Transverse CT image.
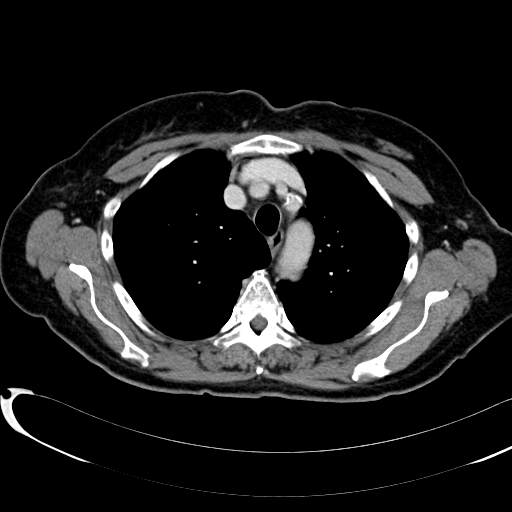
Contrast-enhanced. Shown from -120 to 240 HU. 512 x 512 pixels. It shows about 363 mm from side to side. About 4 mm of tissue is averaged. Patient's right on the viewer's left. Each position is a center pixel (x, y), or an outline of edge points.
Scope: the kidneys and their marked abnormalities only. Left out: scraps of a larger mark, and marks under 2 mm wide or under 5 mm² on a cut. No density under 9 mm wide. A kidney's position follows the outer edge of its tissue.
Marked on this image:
No kidney is on this slice, which lies roughly 20 cm above the level of the kidneys.